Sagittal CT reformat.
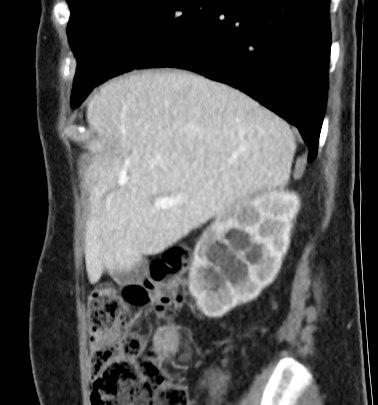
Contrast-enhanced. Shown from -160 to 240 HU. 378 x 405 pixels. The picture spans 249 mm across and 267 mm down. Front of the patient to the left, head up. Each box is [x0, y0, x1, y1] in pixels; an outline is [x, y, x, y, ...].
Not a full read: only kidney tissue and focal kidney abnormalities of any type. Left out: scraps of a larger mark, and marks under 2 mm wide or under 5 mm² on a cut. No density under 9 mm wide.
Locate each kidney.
Right kidney [187, 189, 302, 320].
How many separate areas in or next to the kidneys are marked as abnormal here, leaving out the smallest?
None.
No focal abnormality is marked in the right kidney on this image.